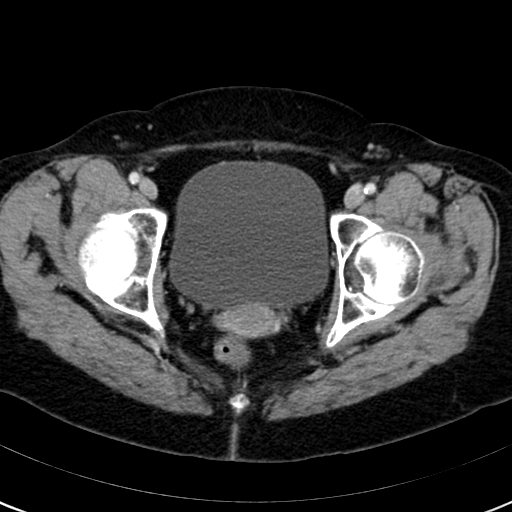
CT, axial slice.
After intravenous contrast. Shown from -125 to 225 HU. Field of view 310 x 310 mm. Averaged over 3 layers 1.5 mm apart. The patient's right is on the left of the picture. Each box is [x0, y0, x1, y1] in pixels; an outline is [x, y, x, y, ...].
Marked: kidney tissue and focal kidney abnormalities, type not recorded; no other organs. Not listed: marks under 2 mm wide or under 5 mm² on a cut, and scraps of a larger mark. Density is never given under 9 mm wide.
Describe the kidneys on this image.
The slice lies below the level of the kidneys, by about 19 cm; no kidney tissue is cut.